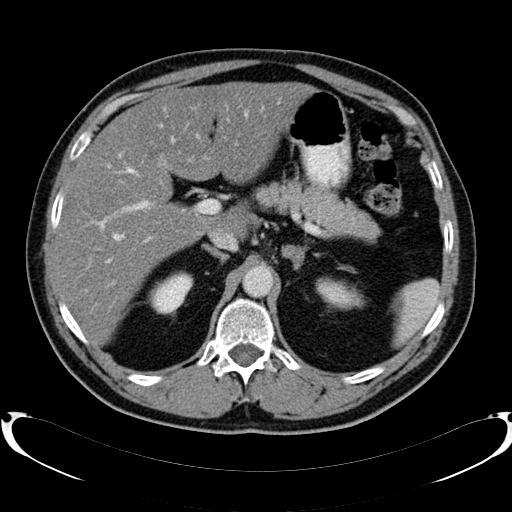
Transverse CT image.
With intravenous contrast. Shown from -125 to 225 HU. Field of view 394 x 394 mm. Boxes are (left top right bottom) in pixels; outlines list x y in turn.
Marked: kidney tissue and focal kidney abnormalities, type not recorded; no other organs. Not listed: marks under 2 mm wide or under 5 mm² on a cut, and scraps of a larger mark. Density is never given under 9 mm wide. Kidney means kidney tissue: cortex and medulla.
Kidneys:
The right renal parenchyma is at (150 271 194 316), at the level of its upper pole. Left kidney tissue: (314 278 361 310); the slice crosses its upper pole.
No focal abnormality is marked in either kidney on this image.